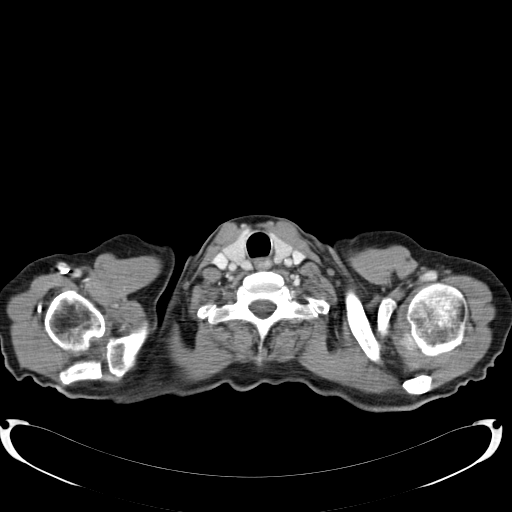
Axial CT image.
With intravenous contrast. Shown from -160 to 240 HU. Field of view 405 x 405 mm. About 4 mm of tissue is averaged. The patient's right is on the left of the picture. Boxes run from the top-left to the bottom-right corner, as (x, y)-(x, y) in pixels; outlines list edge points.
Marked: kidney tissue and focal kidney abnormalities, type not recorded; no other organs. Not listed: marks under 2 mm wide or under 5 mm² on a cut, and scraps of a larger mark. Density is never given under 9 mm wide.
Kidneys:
The slice lies above the level of the kidney, by roughly 30 cm; no kidney tissue is cut.